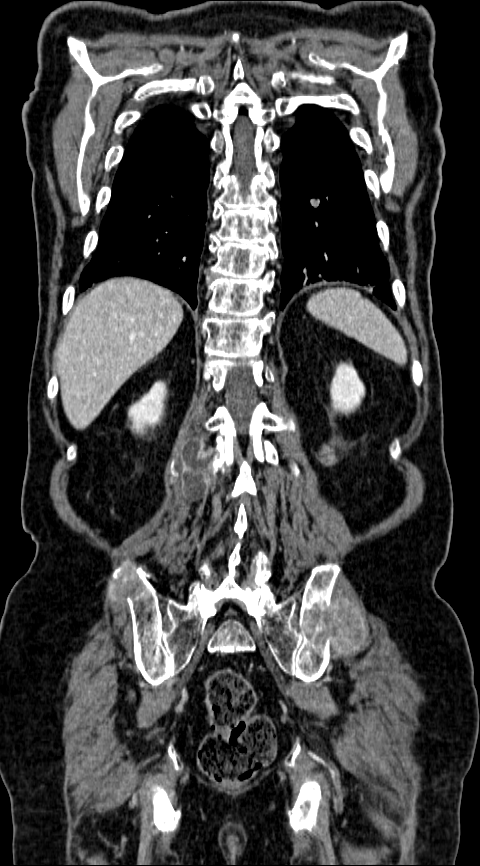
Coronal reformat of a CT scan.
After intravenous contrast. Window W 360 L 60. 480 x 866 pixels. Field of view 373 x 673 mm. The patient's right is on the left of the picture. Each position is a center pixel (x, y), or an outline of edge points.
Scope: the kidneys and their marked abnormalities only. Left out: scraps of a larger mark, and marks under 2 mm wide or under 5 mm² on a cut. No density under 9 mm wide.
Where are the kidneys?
Right kidney tissue: outline (158, 382) (167, 386) (167, 391) (164, 395) (164, 398) (166, 400) (165, 409) (153, 424) (150, 432) (142, 432) (138, 434) (129, 428) (128, 409) (139, 399) (145, 396) (151, 390) (151, 386). Left kidney tissue: outline (339, 363) (353, 363) (365, 388) (364, 395) (361, 400) (361, 405) (357, 405) (354, 409) (339, 409) (337, 405) (334, 405) (332, 403) (330, 396) (332, 380) (336, 369) (340, 365).
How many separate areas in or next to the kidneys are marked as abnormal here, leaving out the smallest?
One.
- 17 x 15 mm focal abnormality of the left kidney, at center (328, 454); on this cut it lies apart from the kidney tissue, which it reaches on other slices; average density 65 HU.
The right kidney shows no marked focal abnormality here.